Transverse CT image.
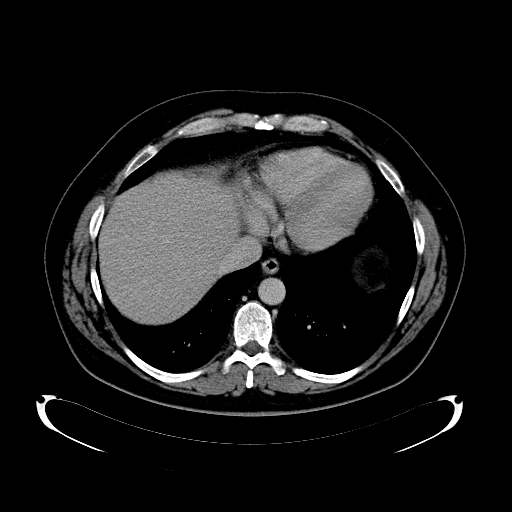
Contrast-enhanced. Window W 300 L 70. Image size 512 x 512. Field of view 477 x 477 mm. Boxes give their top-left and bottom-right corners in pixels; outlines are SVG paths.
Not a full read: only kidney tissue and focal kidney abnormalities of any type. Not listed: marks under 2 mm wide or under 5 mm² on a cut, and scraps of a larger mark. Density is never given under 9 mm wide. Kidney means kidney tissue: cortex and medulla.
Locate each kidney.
This slice is roughly 7 cm above the level of the kidneys and shows no kidney.
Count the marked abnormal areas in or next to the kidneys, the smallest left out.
None.